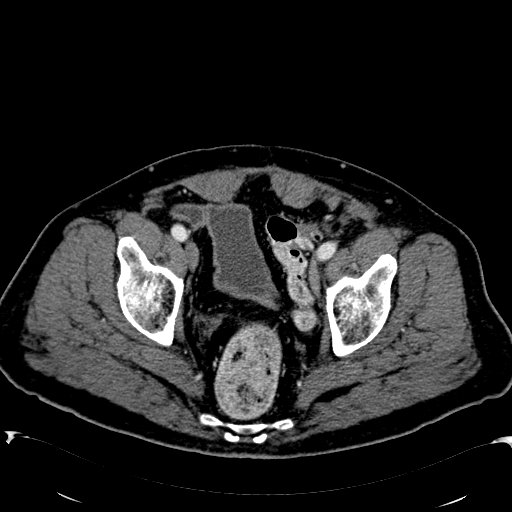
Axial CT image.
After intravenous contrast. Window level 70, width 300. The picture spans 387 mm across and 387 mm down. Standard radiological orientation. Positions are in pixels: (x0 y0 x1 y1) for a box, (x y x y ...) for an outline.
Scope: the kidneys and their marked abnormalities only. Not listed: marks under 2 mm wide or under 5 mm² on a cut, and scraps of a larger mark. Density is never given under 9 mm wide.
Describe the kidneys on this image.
No kidney is on this slice, which lies about 15 cm below the level of the kidneys.